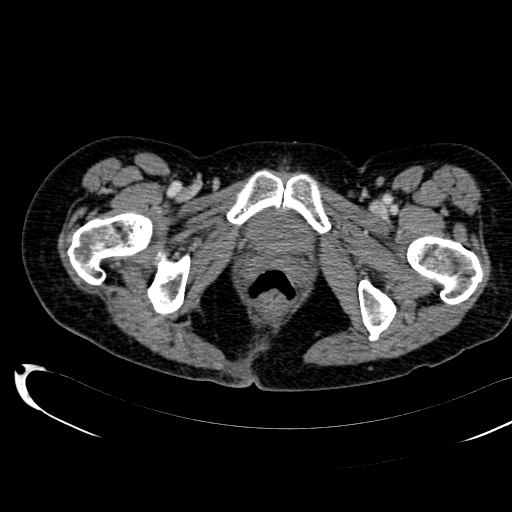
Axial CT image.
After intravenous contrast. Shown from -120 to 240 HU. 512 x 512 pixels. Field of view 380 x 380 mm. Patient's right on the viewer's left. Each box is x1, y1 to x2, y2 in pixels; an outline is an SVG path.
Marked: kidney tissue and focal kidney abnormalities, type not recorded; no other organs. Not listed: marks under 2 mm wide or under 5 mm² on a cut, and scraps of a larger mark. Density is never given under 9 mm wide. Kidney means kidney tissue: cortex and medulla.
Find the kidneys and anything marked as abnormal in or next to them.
This slice is roughly 23 cm below the level of the kidneys and shows no kidney.